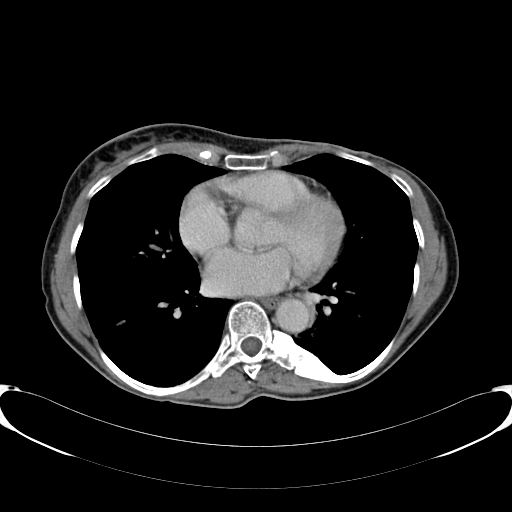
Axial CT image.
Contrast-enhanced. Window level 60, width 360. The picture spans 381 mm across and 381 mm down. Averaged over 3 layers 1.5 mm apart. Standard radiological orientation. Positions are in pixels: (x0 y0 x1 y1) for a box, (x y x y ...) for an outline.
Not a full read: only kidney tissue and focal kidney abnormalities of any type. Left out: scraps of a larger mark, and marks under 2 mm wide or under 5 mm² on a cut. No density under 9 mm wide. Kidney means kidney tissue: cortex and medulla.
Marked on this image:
The slice lies above the level of the kidneys, by about 9 cm; no kidney tissue is cut.